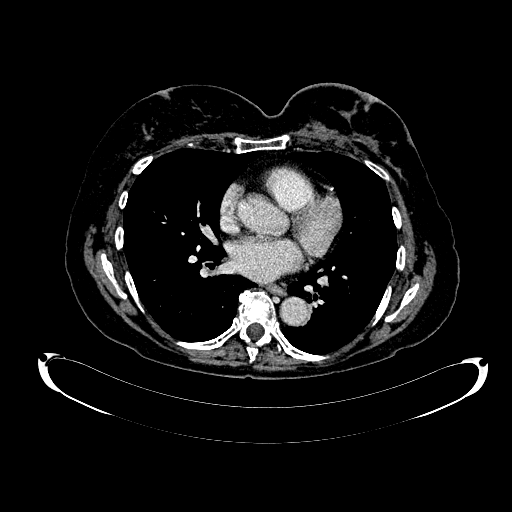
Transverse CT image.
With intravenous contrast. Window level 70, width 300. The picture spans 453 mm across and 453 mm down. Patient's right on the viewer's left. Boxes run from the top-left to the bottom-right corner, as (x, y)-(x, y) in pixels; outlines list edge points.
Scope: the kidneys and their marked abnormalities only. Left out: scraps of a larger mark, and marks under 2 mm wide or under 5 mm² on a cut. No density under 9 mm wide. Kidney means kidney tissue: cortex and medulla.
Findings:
No kidney is on this slice, which lies roughly 12 cm above the level of the kidneys.